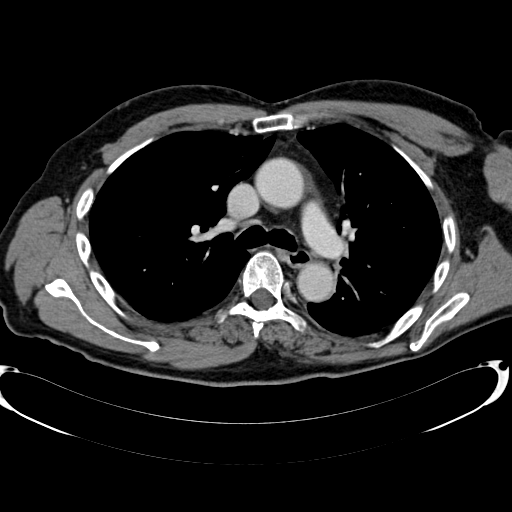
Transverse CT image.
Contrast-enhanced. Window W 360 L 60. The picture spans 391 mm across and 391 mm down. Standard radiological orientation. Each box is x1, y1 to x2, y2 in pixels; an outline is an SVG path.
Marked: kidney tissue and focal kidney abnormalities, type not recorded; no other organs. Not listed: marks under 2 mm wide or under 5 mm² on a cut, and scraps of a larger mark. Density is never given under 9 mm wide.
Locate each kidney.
No kidney is on this slice, which lies roughly 18 cm above the level of the kidneys.
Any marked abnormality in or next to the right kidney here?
No.
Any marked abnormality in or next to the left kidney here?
No.